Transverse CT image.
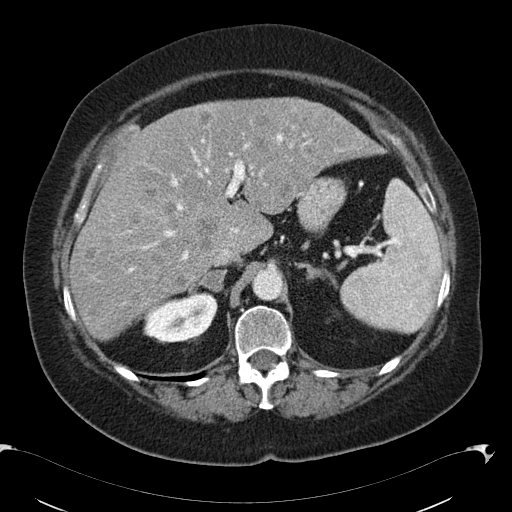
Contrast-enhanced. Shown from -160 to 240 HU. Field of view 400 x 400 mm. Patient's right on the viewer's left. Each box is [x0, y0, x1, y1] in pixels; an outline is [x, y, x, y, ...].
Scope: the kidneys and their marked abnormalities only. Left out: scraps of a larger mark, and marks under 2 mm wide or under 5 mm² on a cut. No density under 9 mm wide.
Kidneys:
Right kidney [145, 294, 219, 344], at the level of its upper pole. The left kidney ends at about this level.
No focal abnormality is marked in the right kidney on this image.